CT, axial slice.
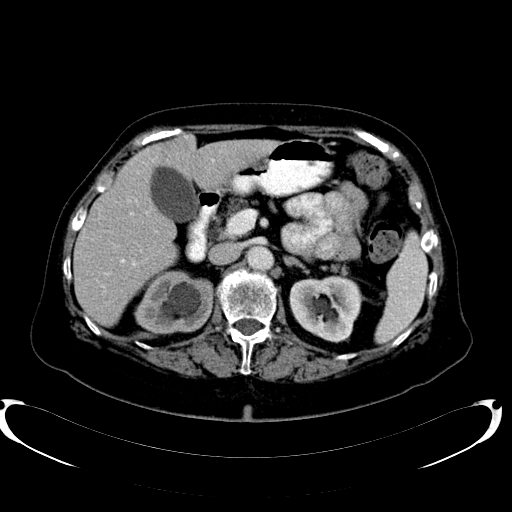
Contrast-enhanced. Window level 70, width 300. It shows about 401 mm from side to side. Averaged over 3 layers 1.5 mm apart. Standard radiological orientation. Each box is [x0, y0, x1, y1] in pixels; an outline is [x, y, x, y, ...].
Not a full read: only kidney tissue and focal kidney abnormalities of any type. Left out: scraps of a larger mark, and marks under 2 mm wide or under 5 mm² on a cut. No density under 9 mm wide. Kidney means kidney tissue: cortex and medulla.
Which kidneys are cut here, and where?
Right kidney tissue: [136, 269, 215, 335]. The left renal parenchyma is at [288, 275, 363, 344], cut through its upper third.
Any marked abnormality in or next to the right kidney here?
No. No lesion is recorded in the right kidney on this cut.
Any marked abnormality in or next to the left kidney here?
No. No focal abnormality is marked in the left kidney on this image.